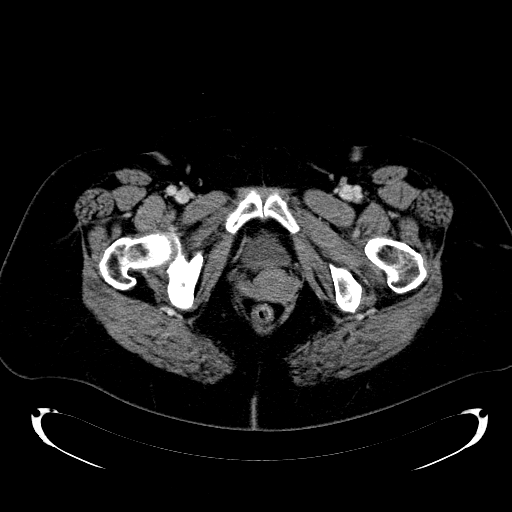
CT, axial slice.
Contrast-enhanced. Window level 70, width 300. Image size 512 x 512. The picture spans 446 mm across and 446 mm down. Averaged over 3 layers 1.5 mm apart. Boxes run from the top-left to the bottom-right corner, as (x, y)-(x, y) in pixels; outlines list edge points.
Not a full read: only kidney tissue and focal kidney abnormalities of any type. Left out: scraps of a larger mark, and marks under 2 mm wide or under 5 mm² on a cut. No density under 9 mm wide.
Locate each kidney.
No kidney is on this slice, which lies about 18 cm below the level of the kidneys.
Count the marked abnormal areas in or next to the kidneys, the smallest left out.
None.